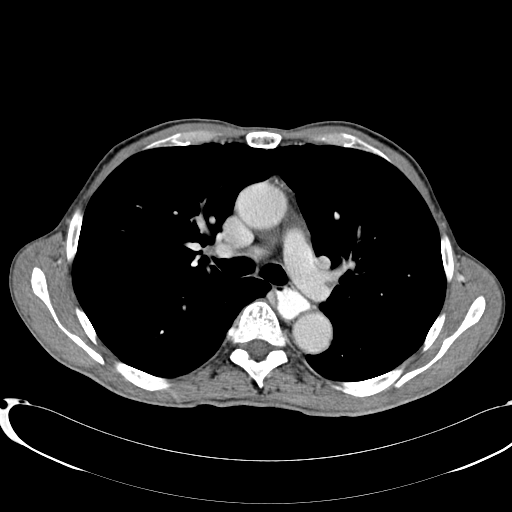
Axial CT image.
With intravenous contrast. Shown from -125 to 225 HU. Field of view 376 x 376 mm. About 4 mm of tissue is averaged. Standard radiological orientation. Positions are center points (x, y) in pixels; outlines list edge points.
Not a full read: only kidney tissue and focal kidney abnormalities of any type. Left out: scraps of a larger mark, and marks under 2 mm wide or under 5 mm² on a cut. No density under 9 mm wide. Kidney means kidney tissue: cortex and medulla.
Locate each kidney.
The slice lies above the level of the kidneys, by roughly 15 cm; no kidney tissue is cut.
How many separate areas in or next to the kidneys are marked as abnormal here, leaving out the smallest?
None.